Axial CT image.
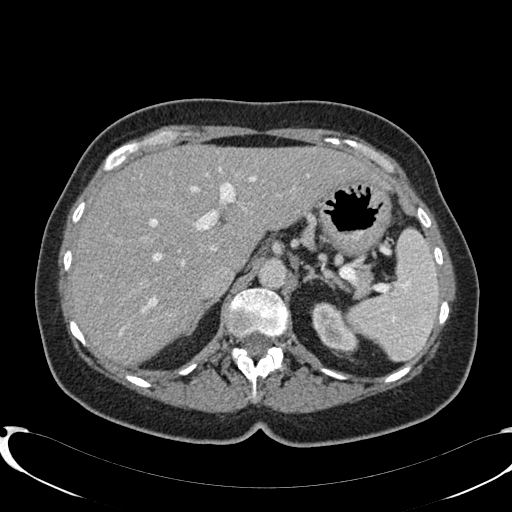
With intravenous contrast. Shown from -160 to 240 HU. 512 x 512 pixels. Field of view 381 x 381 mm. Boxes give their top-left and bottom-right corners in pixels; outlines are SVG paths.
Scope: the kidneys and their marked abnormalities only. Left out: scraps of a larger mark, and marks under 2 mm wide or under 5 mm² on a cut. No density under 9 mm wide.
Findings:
This cut lies at the very end of the right kidney. Left kidney x1=310 y1=302 x2=358 y2=354, at the level of its upper pole.
No focal lesion is recorded in the left kidney on this cut.